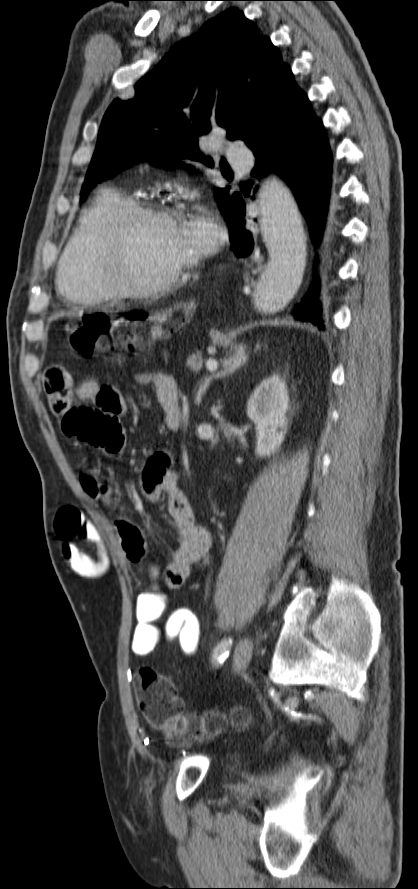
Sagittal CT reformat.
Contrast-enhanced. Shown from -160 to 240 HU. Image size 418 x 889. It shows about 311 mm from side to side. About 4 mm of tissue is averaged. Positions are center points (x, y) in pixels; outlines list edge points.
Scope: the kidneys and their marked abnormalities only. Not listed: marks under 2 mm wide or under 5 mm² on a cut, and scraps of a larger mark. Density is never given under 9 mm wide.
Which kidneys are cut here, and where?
Left kidney tissue: outline (273, 375) (281, 375) (289, 396) (286, 411) (286, 421) (284, 423) (285, 437) (275, 451) (264, 457) (258, 457) (256, 452) (256, 430) (255, 426) (248, 417) (247, 403) (255, 388) (260, 382) (263, 379) (267, 379).
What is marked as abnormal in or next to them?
- Lesion of the left kidney, at center (279, 430); under 5 mm on this cut.